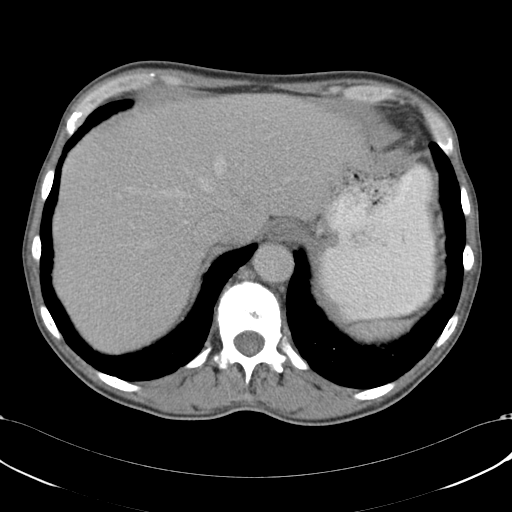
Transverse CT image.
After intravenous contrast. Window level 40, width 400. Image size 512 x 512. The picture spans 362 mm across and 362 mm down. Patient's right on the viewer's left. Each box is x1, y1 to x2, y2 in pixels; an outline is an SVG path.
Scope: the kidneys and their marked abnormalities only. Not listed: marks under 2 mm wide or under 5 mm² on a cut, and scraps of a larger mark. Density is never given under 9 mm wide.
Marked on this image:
This slice is less than 3 cm above the level of the kidneys and shows no kidney.